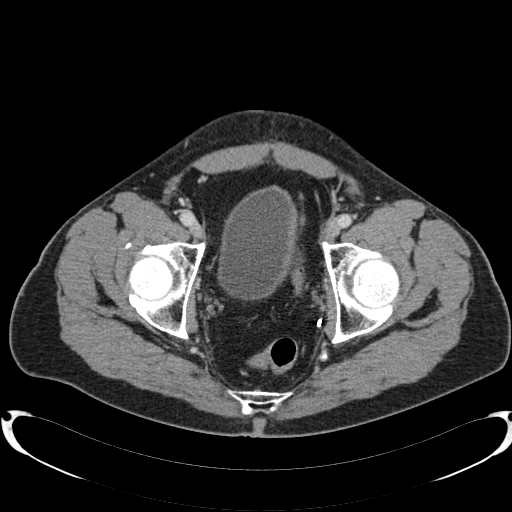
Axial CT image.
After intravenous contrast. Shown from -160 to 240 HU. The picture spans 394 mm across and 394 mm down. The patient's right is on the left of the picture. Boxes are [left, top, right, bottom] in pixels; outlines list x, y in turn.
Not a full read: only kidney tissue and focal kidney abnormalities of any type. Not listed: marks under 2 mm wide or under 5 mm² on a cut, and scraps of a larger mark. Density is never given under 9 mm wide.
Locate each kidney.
This slice is roughly 15 cm below the level of the kidneys and shows no kidney.
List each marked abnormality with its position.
None.